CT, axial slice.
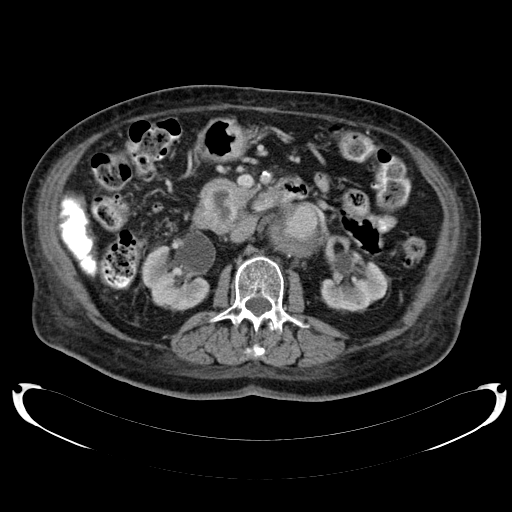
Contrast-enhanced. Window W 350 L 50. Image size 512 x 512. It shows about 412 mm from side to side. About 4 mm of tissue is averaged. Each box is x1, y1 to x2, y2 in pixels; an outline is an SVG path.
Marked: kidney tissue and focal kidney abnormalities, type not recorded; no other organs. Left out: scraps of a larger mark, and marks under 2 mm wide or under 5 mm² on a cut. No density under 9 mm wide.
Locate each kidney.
Right kidney tissue: x1=141 y1=245 x2=209 y2=311, cut through its mid portion. The left renal parenchyma is at x1=319 y1=260 x2=390 y2=314, at the level of its mid portion.
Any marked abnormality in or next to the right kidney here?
Yes. Lesion of the right kidney, at x1=149 y1=244 x2=161 y2=253; seen only at its margin on this cut.
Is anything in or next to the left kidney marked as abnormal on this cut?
Yes. Lesion of the left kidney, lateral part, 6 x 5 mm, at x1=385 y1=276 x2=393 y2=284.